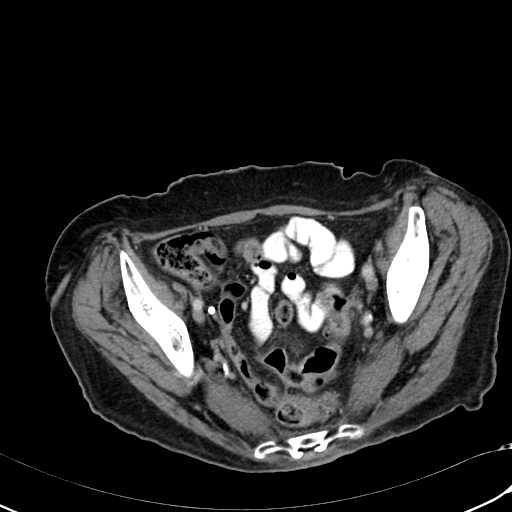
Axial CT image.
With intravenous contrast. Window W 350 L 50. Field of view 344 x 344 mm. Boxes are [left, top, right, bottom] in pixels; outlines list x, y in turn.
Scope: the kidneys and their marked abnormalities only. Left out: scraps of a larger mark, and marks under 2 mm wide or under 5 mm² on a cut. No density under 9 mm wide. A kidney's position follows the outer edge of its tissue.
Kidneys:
No kidney is on this slice, which lies about 11 cm below the level of the kidneys.